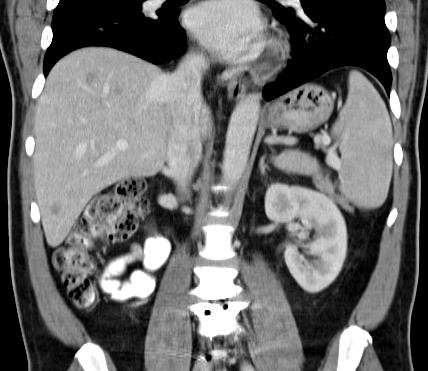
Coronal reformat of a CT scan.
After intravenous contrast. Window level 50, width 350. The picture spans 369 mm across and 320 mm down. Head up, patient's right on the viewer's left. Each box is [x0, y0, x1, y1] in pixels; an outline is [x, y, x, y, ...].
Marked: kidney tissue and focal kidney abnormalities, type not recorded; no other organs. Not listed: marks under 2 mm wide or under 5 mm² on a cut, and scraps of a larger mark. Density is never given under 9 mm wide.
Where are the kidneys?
The right kidney is not seen on this cut. Left kidney tissue: outline [273, 183, 284, 183, 292, 187, 312, 190, 315, 192, 326, 194, 326, 196, 338, 207, 345, 220, 347, 231, 347, 253, 345, 262, 336, 280, 329, 287, 317, 294, 309, 294, 304, 291, 291, 275, 284, 259, 284, 251, 286, 248, 296, 247, 298, 251, 303, 254, 306, 261, 311, 264, 316, 259, 316, 257, 312, 256, 305, 251, 301, 238, 306, 239, 306, 241, 307, 242, 313, 238, 316, 233, 312, 230, 308, 231, 297, 218, 296, 218, 293, 221, 288, 221, 284, 223, 271, 221, 268, 218, 265, 211, 265, 200, 267, 191, 270, 185].
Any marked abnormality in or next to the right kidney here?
No.
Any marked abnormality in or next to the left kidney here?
No. No focal abnormality is marked in the left kidney on this image.